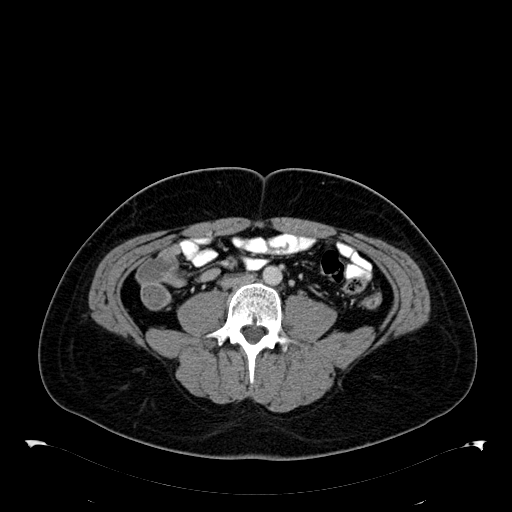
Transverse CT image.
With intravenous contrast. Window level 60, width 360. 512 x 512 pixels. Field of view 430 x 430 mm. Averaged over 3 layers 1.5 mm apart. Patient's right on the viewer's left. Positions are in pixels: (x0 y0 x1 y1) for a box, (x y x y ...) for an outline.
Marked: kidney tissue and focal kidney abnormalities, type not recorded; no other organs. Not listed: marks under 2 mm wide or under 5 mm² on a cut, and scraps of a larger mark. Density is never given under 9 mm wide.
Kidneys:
No kidney is on this slice, which lies roughly 3 cm below the level of the kidneys.